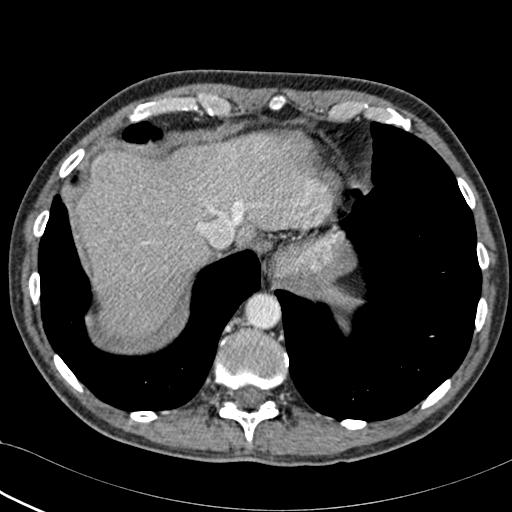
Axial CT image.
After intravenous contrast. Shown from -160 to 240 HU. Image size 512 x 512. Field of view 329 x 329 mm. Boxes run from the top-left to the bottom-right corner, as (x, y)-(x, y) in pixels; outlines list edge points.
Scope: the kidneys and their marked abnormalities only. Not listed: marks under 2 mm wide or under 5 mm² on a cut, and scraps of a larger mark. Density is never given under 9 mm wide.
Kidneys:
This slice is roughly 3 cm above the level of the kidney and shows no kidney.